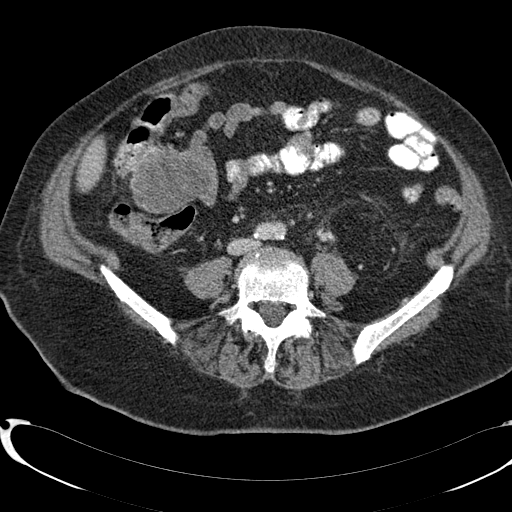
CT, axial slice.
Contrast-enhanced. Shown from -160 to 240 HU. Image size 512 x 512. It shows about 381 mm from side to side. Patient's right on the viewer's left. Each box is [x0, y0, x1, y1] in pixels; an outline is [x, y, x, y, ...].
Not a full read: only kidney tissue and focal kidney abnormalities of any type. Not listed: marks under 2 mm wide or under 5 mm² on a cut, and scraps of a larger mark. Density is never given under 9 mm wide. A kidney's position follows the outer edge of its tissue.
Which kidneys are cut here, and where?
This slice is less than 3 cm below the level of the kidneys and shows no kidney.
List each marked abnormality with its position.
None.